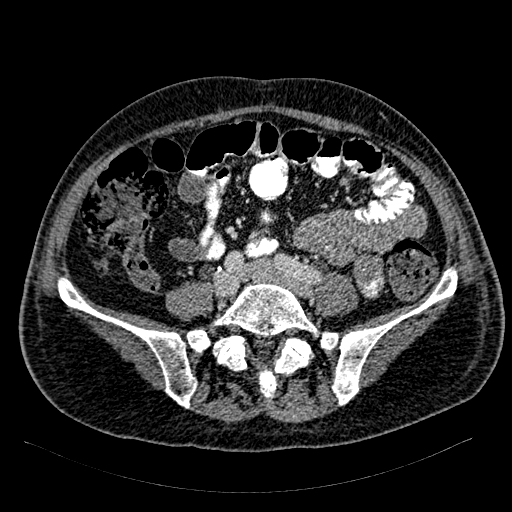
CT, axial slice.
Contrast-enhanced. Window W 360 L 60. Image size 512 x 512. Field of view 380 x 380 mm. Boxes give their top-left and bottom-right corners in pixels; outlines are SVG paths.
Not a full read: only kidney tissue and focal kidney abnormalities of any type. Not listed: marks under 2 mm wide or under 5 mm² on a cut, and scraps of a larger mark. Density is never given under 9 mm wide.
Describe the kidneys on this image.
This slice is roughly 3 cm below the level of the kidneys and shows no kidney.